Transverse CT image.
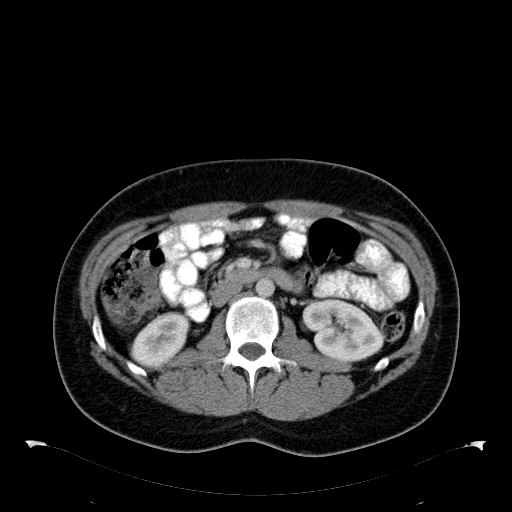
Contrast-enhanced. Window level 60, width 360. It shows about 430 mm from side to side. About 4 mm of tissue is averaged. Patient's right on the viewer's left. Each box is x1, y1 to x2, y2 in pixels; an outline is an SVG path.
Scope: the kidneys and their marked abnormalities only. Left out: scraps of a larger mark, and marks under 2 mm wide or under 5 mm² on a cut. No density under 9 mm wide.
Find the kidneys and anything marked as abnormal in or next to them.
Right kidney x1=129 y1=311 x2=191 y2=371; the slice crosses its lower third. Left kidney x1=302 y1=298 x2=385 y2=364.
No focal abnormality is marked in either kidney on this image.